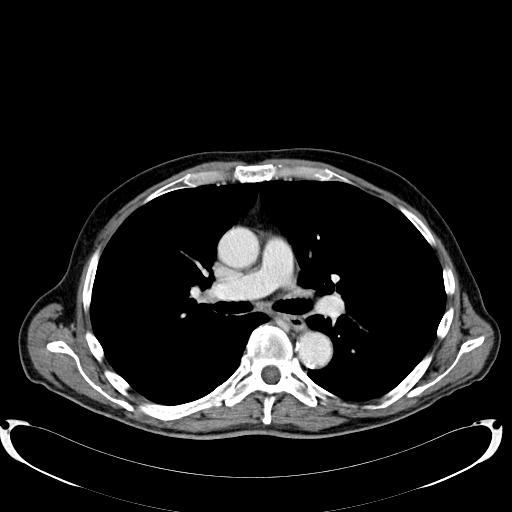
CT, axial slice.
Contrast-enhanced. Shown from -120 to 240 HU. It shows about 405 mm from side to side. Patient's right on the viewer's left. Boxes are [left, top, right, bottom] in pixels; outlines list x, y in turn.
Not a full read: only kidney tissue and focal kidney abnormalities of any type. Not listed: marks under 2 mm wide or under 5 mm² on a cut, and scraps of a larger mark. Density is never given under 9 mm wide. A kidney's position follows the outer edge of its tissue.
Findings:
This slice is about 17 cm above the level of the kidney and shows no kidney.